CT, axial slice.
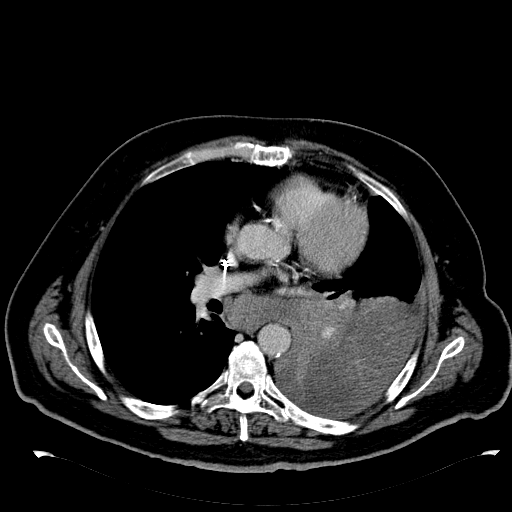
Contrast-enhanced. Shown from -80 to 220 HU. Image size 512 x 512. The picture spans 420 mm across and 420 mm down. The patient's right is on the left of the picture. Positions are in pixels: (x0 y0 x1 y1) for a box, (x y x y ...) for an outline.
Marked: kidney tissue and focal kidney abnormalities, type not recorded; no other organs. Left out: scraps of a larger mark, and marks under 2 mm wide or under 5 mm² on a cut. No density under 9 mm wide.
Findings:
This slice is roughly 15 cm above the level of the kidneys and shows no kidney.